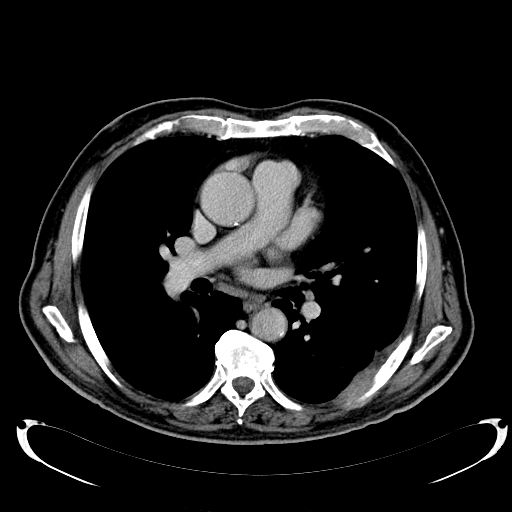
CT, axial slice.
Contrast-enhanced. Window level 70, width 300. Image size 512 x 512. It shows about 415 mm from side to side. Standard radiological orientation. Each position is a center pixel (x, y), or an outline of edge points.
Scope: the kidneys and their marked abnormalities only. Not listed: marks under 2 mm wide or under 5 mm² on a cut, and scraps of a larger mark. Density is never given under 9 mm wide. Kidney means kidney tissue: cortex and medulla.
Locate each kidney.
This slice is about 17 cm above the level of the kidneys and shows no kidney.
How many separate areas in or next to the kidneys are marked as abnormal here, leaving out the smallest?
None.